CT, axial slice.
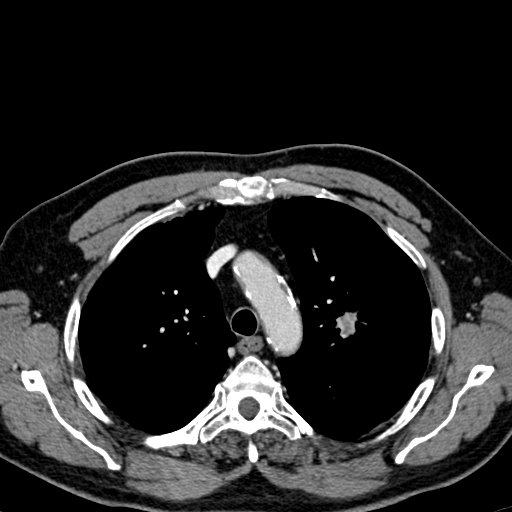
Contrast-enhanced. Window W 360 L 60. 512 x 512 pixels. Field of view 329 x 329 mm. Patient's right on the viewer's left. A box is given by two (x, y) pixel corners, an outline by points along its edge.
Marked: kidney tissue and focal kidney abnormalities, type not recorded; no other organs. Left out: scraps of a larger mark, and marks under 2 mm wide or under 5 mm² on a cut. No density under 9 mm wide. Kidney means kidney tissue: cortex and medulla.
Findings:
This slice is about 16 cm above the level of the kidneys and shows no kidney.